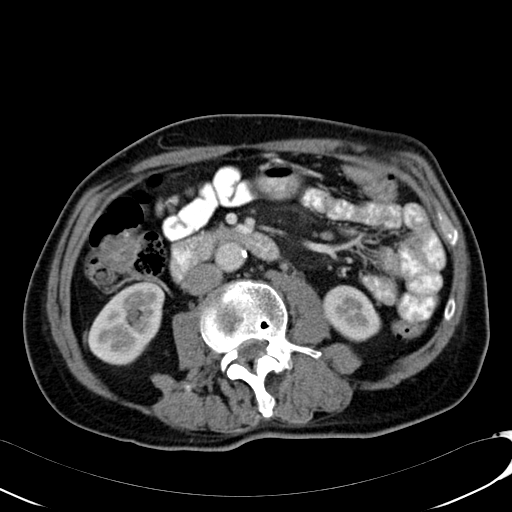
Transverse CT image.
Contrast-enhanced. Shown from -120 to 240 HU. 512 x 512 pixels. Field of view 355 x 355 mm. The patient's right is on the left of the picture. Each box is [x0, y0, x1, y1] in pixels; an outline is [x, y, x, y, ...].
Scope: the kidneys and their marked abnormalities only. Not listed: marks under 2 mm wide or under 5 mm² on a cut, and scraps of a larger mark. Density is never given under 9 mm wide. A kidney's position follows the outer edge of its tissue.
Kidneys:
Right kidney [87, 281, 166, 365]. Left kidney [323, 284, 381, 342], at the level of its lower pole.
No focal abnormality is marked in either kidney on this image.